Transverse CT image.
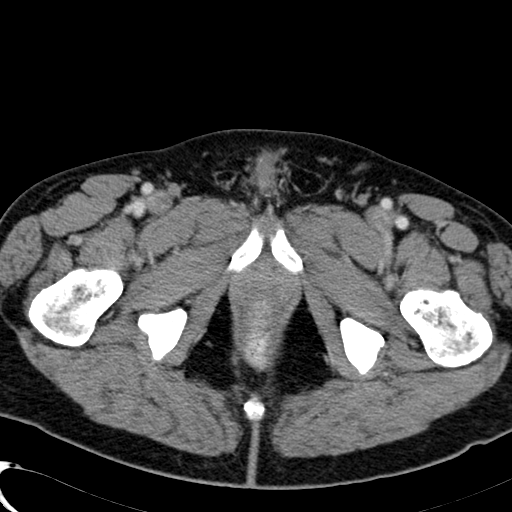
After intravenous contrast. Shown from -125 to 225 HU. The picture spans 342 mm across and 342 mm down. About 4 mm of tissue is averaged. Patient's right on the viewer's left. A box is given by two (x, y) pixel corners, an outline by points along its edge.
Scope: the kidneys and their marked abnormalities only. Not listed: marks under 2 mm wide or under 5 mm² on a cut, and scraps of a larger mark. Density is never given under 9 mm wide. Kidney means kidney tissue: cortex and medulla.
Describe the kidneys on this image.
The slice lies below the level of the kidneys, by roughly 18 cm; no kidney tissue is cut.